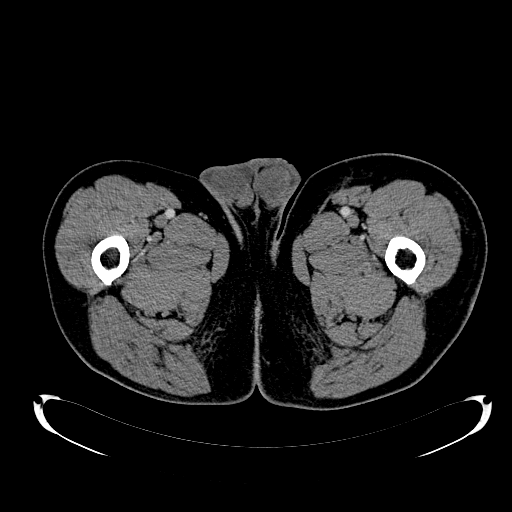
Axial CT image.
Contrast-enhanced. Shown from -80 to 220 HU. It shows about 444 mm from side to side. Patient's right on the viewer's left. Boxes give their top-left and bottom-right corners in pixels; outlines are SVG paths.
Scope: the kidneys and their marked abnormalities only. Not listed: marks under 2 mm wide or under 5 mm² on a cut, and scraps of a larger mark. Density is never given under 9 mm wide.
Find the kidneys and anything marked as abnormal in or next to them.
No kidney is on this slice, which lies roughly 27 cm below the level of the kidneys.